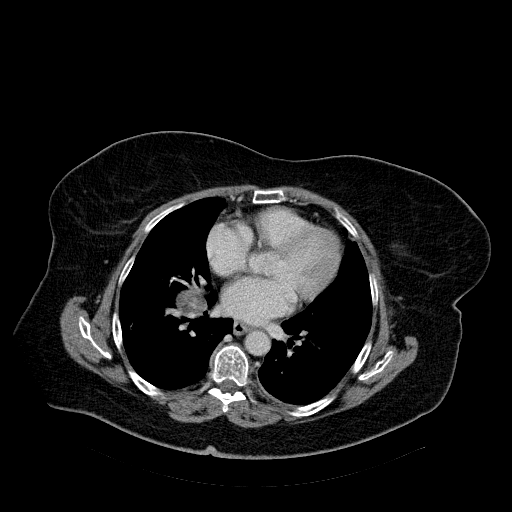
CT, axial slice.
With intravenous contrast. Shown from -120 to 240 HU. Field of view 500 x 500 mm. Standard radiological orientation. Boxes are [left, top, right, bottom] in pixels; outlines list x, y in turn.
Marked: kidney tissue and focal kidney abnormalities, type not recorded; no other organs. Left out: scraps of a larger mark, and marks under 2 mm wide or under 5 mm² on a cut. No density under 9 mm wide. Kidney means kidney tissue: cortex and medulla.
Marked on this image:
This slice is roughly 12 cm above the level of the kidneys and shows no kidney.